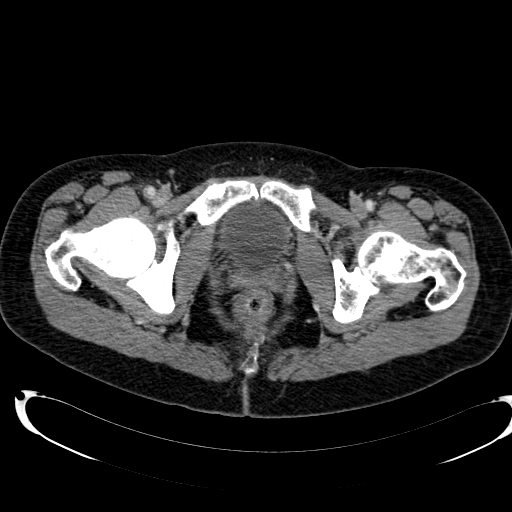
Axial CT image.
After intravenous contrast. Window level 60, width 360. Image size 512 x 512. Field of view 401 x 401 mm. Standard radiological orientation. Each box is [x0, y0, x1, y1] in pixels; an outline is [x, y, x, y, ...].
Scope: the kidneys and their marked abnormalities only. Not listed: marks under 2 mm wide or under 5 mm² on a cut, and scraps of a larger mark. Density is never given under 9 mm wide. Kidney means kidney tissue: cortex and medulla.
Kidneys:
No kidney is on this slice, which lies roughly 15 cm below the level of the kidneys.